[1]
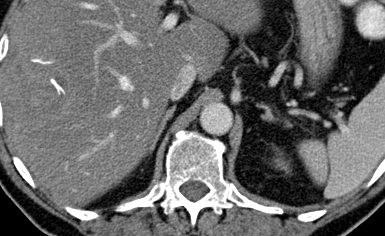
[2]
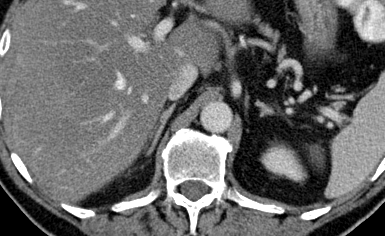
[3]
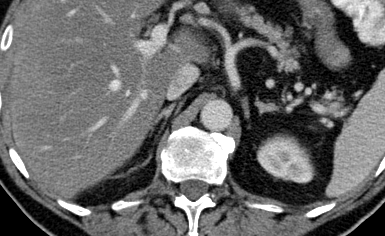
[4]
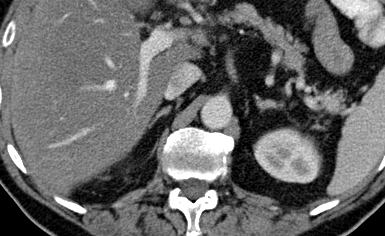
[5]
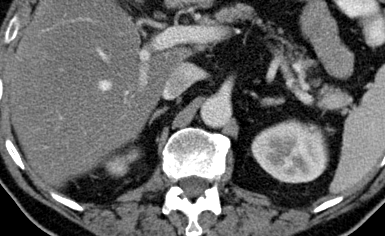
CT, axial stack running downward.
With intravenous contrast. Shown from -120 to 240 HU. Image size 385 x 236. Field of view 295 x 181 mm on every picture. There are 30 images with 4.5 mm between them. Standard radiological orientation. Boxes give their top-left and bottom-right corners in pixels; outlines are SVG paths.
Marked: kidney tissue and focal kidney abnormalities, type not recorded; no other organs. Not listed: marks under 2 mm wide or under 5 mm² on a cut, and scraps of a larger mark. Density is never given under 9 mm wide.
Left kidney: first seen on image 1. The right kidney comes into view on image 5. On image 5, right kidney x1=104 y1=145 x2=142 y2=177 and left kidney x1=250 y1=119 x2=330 y2=185. No focal lesion is marked on images 1 to 5.
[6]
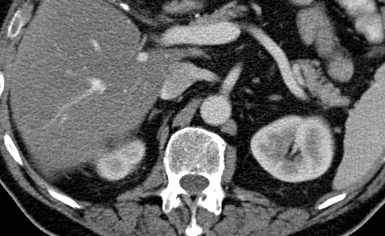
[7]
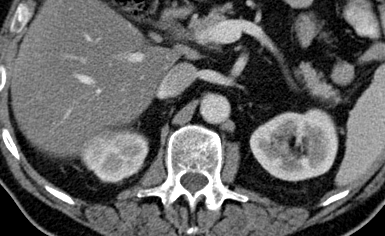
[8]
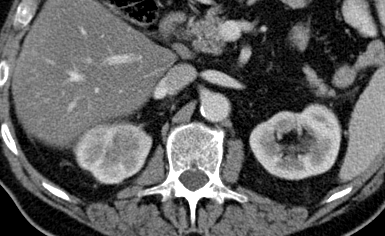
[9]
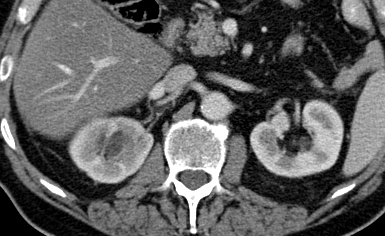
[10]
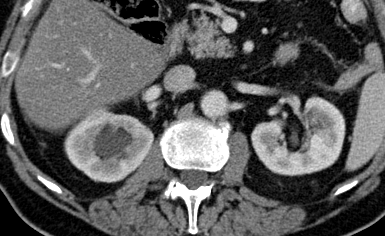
On image 9, right kidney x1=67 y1=115 x2=155 y2=186 and left kidney x1=248 y1=98 x2=345 y2=179. Images 6 to 10: no focal lesion recorded.
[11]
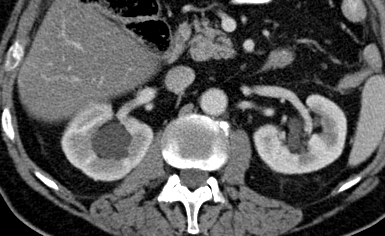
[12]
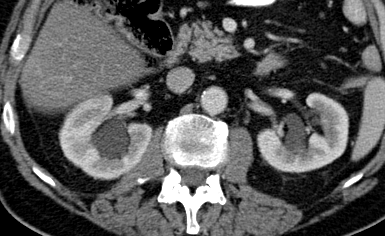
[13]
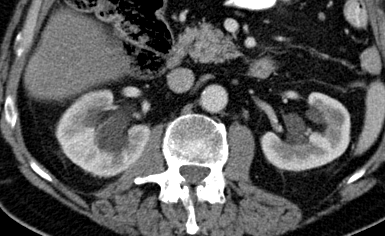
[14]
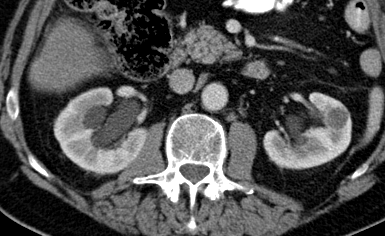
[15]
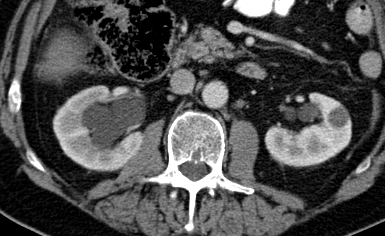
Image 14: right kidney x1=53 y1=85 x2=149 y2=175 and left kidney outline M312 92H321L322 94L328 95L331 98L341 102L347 108L346 110L341 107H335L330 109L327 113L326 119L327 122L333 128L339 129L344 127L348 123L347 121L351 117L352 129L349 146L337 158L331 160L328 163L321 164L320 166L309 168L279 167L269 158L268 154L266 153L264 146V137L266 133L270 132L271 130H275L276 132H278L280 136L287 139L289 142L294 145L295 143L303 142L305 140L303 134L307 132L309 129H319L325 127L324 121L322 120L320 112L309 102V94H311Z. The left kidney shows a focal lesion that goes on past image 15.
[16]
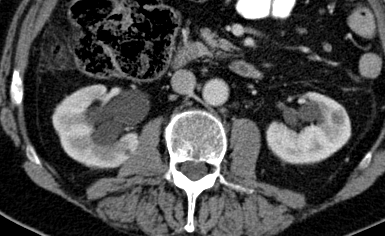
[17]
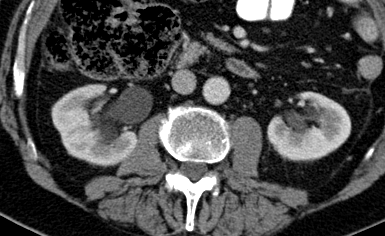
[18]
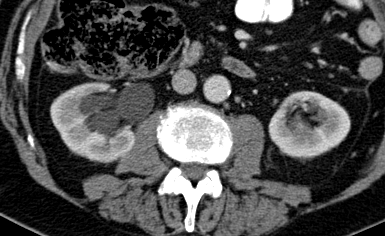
Image 16: right kidney x1=51 y1=83 x2=142 y2=169 and left kidney x1=264 y1=90 x2=353 y2=166. The left kidney has a focal lesion of 18 mm, anterolateral part, at the junction of the lower pole and mid portion, seen from image 13 to 16; on image 14 it is at outline M334 107L344 108L347 110L349 116L348 121L346 122L348 123L345 127L340 129L332 128L327 123L326 120V115L328 110Z; mean about 30 HU, lower than the kidney tissue beside it (about 120 HU). The right kidney has a focal lesion of 6 mm, posteromedial part, at the junction of the mid portion and upper pole, seen on image 16, x1=124 y1=148 x2=133 y2=157.
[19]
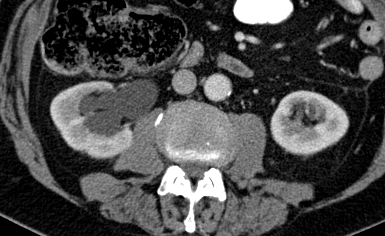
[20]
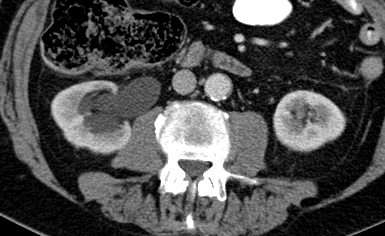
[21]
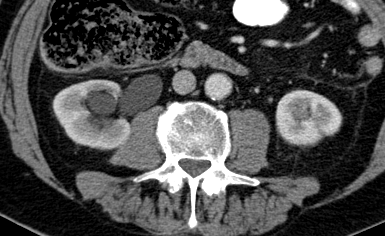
On image 21, right kidney x1=51 y1=78 x2=132 y2=152 and left kidney x1=275 y1=88 x2=344 y2=147. No focal lesion is marked on images 19 to 21.
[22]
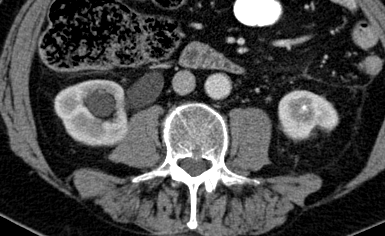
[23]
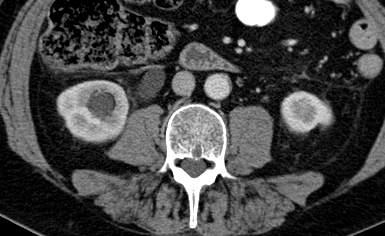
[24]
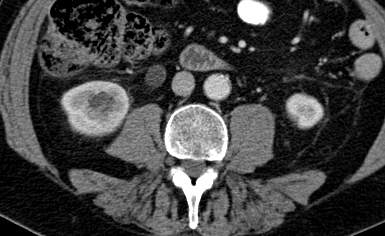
On image 24, right kidney x1=59 y1=79 x2=131 y2=138 and left kidney x1=284 y1=92 x2=326 y2=131. No focal lesion is marked on images 22 to 24.
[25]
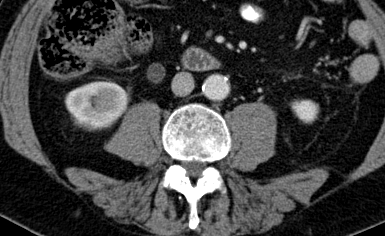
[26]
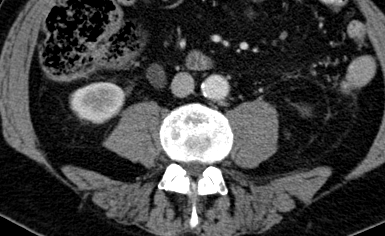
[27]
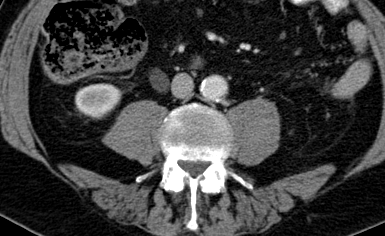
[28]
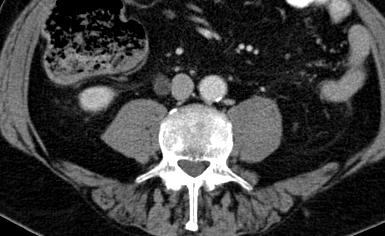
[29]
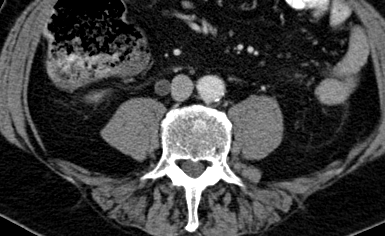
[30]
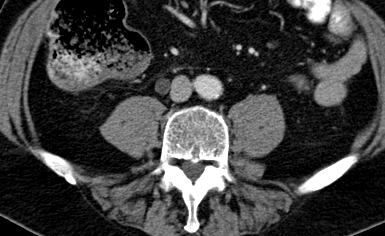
On image 26, right kidney x1=68 y1=80 x2=127 y2=126. No focal lesion is marked on images 25 to 30. The left kidney ends on image 25. The right kidney ends on image 29.
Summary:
The right kidney measures about 13 cm from pole to pole (tissue volume about 180 mL), with one marked focal lesion.
Left kidney: about 12.5 cm long, about 190 mL of kidney tissue, one marked focal lesion.